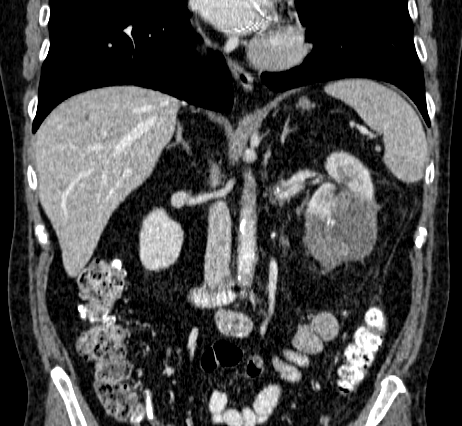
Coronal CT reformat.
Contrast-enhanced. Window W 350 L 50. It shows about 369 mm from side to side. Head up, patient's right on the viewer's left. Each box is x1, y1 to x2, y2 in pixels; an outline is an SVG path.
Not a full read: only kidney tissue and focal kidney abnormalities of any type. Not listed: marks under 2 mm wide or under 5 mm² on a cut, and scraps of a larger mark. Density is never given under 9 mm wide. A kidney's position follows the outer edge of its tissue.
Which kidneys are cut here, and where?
Right kidney x1=139 y1=208 x2=184 y2=272. Left kidney tissue: outline M334 152H347L349 154H352L363 163L372 180L374 200L363 201L362 197H348L346 199H339V201H346V204L336 205L328 208V209L332 212V215L336 220L335 225H327L321 219V216L319 214H310L311 212L307 210V207L309 201L311 200L320 186L326 181L329 175L326 169L327 160L329 156Z.
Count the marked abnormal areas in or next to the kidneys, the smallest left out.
One.
6.6 x 6.0 cm lesion of the left kidney, outline M347 197H363L364 201H375L376 233L374 244L368 255H366L363 259H354L352 261H340L338 263L339 264L336 266L337 268L327 270L315 259L302 240L307 228L306 212L311 211L309 213L310 214H320L321 218L328 225H334L336 221L332 216V213L328 210V207H332L335 205H344L346 202L338 199H345Z; mean about 40 HU, lower than the kidney tissue beside it (about 110 HU).
No focal abnormality is marked in the right kidney on this image.